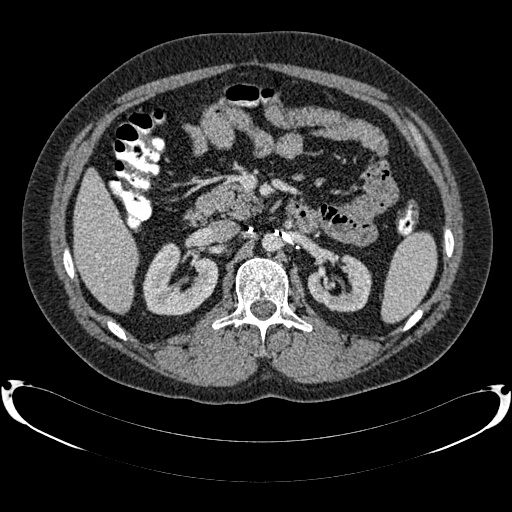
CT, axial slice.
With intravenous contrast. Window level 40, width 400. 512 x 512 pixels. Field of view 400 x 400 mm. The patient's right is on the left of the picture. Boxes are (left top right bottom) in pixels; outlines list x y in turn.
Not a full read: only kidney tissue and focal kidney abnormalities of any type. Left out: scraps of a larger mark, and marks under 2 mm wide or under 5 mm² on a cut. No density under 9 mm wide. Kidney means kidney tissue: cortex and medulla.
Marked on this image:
Right kidney (141 241 220 318). Left kidney tissue: (306 254 373 314).
No focal abnormality is marked in either kidney on this image.